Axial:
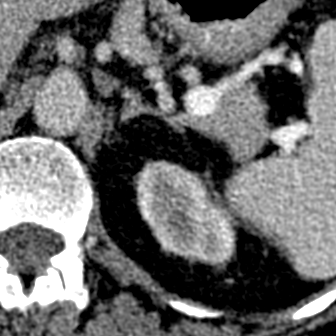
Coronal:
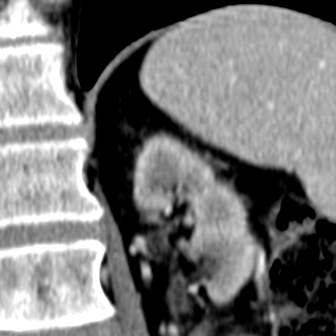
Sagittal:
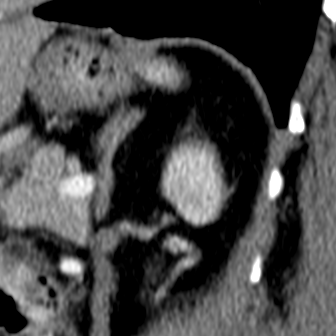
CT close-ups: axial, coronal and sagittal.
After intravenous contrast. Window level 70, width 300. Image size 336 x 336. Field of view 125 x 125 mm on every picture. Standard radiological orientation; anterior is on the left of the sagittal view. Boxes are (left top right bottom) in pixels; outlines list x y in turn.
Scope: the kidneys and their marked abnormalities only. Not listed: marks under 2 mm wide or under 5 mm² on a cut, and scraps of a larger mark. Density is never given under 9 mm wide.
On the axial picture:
Left kidney tissue: outline (149 162 169 162 171 164 176 164 179 168 185 168 189 172 194 172 203 181 205 186 209 189 209 194 213 204 225 211 227 220 233 227 233 238 235 241 233 254 225 263 217 265 213 263 193 261 192 258 171 253 170 250 165 249 161 243 157 241 155 233 152 232 149 229 149 225 143 221 143 217 139 209 139 195 135 193 135 178 139 176 139 172 145 168); the slice crosses its upper pole.
No focal abnormality is recorded in the left kidney on this cut.
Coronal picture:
Left kidney tissue: outline (160 133 178 139 196 151 211 166 218 177 235 191 246 207 249 228 257 250 257 264 248 281 236 295 234 300 225 307 216 306 211 301 204 286 206 274 202 268 202 264 195 260 190 254 189 240 193 234 193 226 195 223 189 212 189 203 185 199 178 199 175 200 170 207 163 212 144 214 140 211 135 202 133 193 133 172 138 152 142 144 147 139).
The left kidney shows no marked focal abnormality here.
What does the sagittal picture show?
Left kidney tissue: outline (187 139 206 140 216 150 226 185 226 196 220 213 214 220 200 227 196 227 181 218 164 197 161 187 162 174 170 152 180 141).
No focal abnormality is marked in the left kidney on this image.